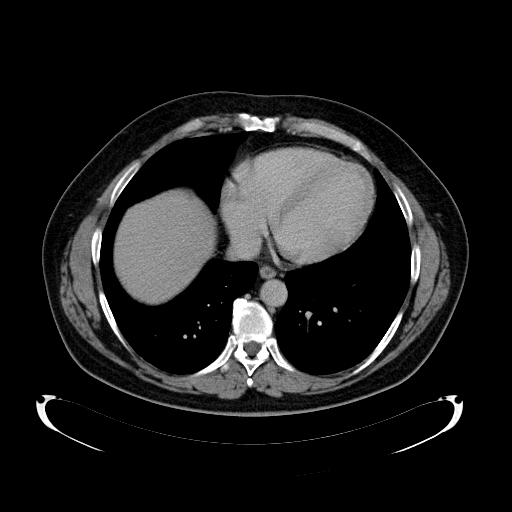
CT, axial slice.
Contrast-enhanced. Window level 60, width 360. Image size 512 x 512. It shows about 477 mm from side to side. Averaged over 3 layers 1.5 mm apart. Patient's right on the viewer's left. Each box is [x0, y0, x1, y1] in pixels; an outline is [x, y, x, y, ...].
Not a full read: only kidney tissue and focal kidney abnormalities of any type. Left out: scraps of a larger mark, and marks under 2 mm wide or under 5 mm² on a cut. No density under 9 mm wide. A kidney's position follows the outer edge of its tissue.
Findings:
The slice lies above the level of the kidneys, by about 9 cm; no kidney tissue is cut.